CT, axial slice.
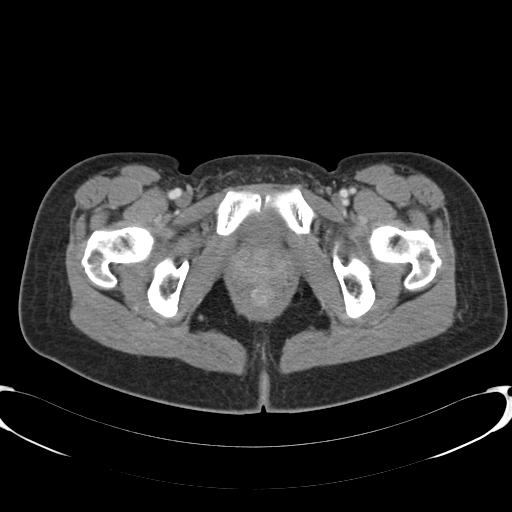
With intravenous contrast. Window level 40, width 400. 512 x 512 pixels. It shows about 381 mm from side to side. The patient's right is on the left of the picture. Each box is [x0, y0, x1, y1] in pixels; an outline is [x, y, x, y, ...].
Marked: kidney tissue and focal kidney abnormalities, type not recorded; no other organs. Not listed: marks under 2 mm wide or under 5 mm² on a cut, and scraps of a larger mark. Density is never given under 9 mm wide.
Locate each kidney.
The slice lies below the level of the kidneys, by about 17 cm; no kidney tissue is cut.
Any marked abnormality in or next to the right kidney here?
No.
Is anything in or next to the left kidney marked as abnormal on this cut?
No.